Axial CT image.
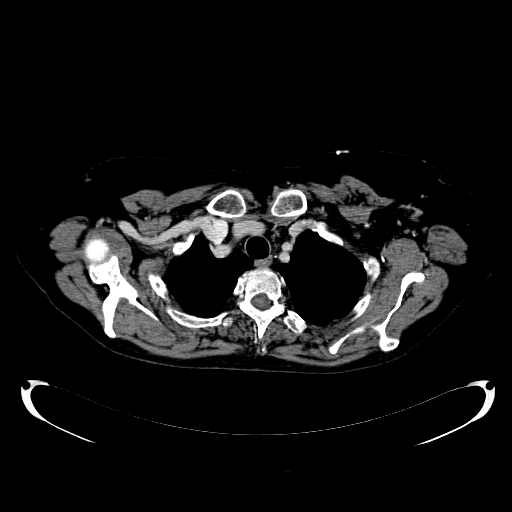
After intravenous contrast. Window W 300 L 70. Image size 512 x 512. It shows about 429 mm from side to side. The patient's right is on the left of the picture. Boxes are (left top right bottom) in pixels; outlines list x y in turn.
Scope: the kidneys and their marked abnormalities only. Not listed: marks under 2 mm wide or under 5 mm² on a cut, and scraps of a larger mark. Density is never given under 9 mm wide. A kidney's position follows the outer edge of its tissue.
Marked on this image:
This slice is roughly 21 cm above the level of the kidney and shows no kidney.